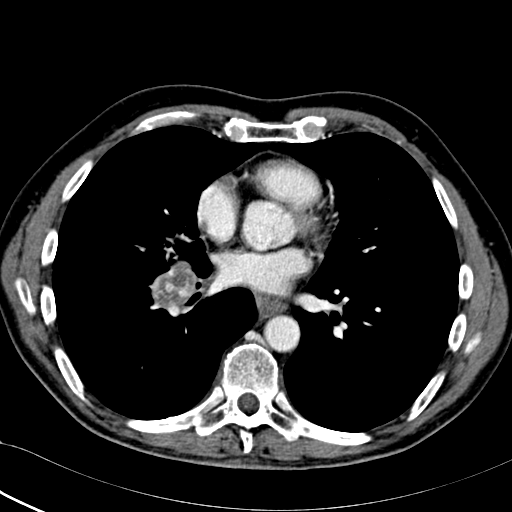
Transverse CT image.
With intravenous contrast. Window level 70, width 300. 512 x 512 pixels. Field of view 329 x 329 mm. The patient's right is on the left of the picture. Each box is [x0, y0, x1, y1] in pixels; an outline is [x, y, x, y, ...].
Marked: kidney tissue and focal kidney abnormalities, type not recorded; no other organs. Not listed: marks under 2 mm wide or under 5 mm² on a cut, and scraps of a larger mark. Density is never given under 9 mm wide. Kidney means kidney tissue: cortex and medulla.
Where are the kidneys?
The slice lies above the level of the kidney, by roughly 11 cm; no kidney tissue is cut.
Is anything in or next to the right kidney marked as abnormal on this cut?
No.
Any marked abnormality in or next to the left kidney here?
No.